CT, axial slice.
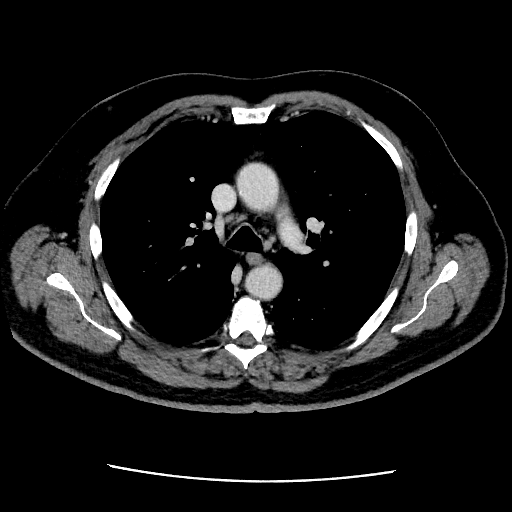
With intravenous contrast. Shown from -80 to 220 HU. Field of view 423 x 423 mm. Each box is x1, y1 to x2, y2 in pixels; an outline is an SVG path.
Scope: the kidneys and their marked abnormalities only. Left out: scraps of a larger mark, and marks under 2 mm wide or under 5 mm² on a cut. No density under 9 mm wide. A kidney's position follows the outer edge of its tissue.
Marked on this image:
No kidney is on this slice, which lies roughly 18 cm above the level of the kidneys.